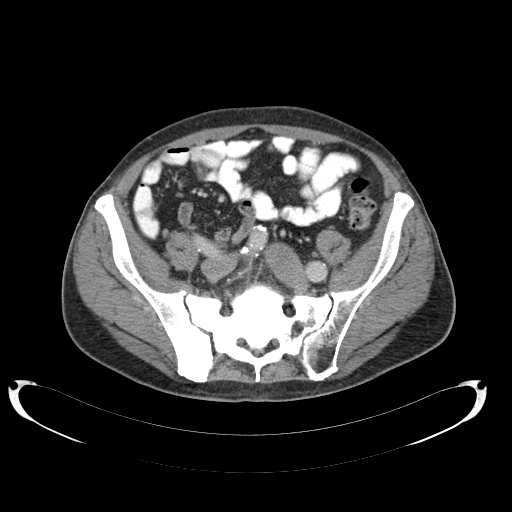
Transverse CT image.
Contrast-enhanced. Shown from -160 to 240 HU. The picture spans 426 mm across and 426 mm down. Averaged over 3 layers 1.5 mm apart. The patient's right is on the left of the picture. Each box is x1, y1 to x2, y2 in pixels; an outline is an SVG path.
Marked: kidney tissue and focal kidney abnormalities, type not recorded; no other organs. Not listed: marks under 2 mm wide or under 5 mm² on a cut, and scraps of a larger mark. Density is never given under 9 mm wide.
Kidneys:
This slice is about 7 cm below the level of the kidneys and shows no kidney.